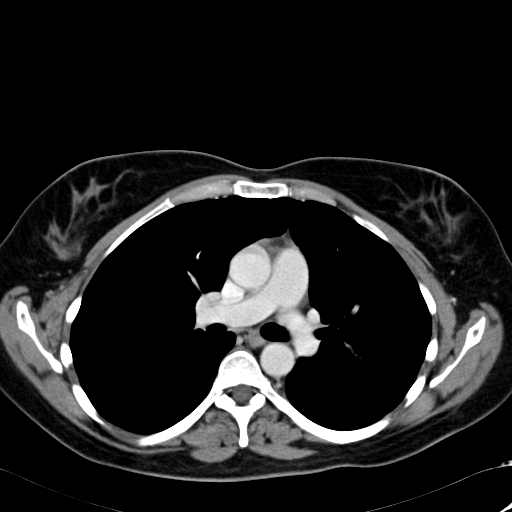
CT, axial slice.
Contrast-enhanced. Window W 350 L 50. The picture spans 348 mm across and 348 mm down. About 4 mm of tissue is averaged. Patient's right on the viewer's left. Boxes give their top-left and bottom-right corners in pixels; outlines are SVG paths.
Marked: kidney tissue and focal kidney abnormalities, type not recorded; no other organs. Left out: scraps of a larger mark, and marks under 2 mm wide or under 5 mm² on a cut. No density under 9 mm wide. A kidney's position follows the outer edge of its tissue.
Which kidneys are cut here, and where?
No kidney is on this slice, which lies roughly 14 cm above the level of the kidneys.
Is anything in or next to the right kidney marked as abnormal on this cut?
No.
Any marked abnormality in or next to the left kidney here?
No.